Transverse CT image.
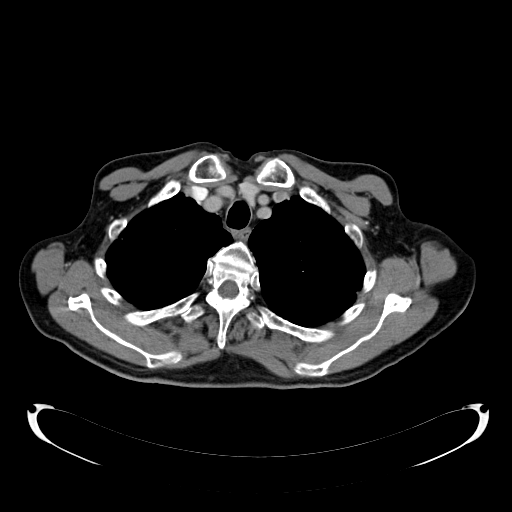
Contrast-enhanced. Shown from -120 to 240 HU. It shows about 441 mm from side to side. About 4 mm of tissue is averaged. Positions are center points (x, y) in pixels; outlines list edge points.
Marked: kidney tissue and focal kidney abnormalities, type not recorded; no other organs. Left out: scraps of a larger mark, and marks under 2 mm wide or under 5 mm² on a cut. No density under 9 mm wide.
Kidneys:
No kidney is on this slice, which lies roughly 22 cm above the level of the kidneys.